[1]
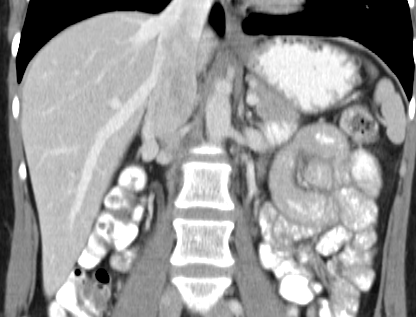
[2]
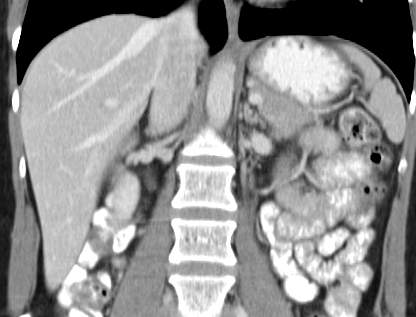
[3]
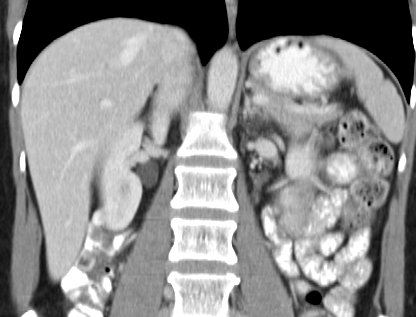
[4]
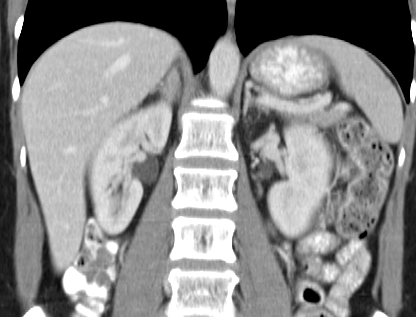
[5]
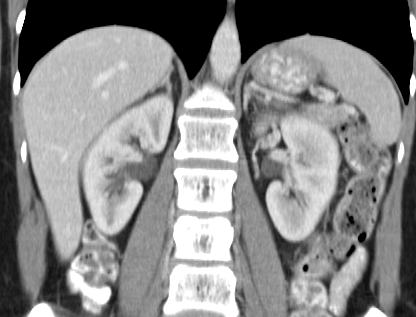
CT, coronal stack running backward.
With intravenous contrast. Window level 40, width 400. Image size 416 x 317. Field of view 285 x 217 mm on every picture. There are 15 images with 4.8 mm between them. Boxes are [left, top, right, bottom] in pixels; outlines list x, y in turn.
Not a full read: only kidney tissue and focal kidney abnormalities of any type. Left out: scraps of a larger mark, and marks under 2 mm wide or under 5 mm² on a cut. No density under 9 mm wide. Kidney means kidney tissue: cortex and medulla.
Right kidney: first seen on image 2. Left kidney: first seen on image 3. Image 3: left kidney [275, 138, 322, 229]. Images 1 to 5: no abnormality recorded.
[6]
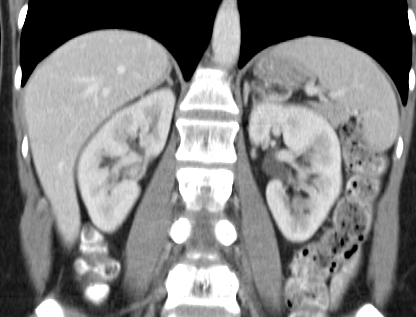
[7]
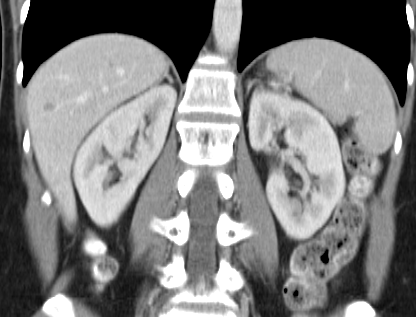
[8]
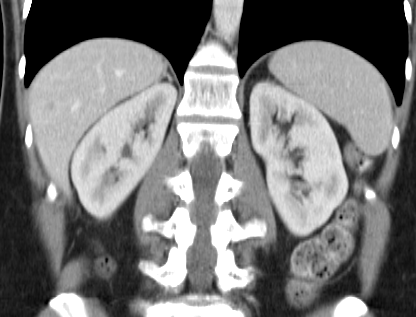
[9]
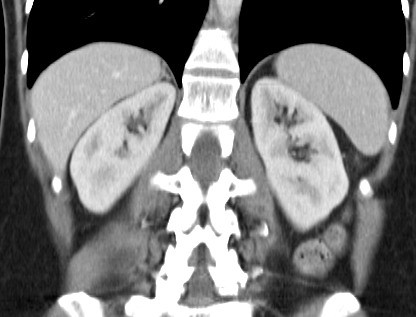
On image 7, right kidney [72, 81, 178, 229] and left kidney [246, 88, 347, 242].
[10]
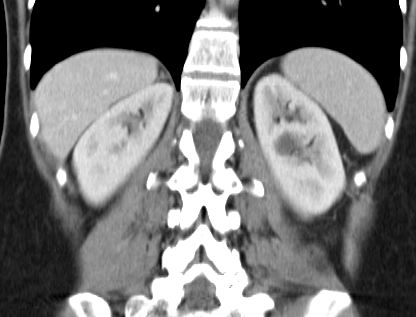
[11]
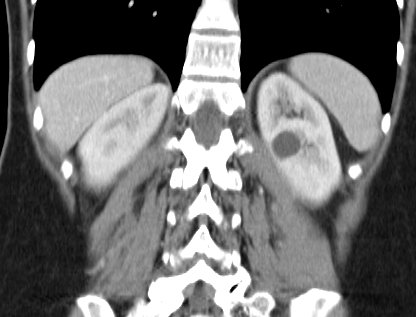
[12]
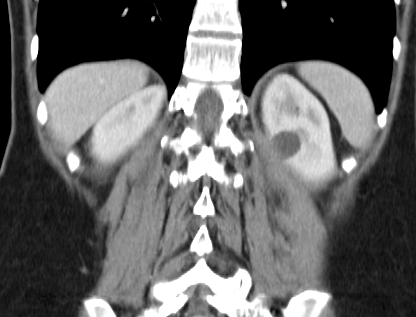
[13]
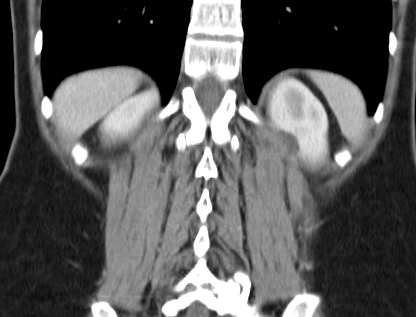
On image 10, right kidney [71, 79, 176, 206] and left kidney [251, 72, 347, 219]. The left kidney has an abnormality of 22 mm, posteromedial part, at the junction of the middle third and upper third, on images 10 to 13, widest on image 11 at [270, 128, 302, 162]; attenuation near 10 HU, close to water in density.
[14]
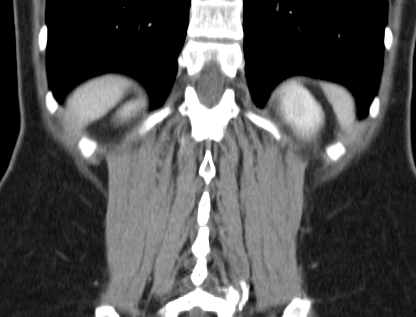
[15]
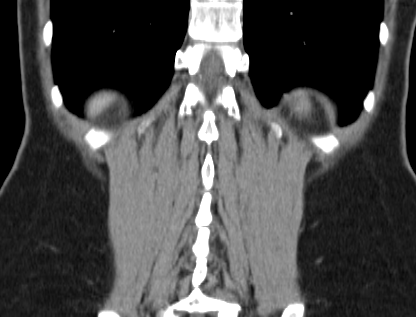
The left kidney ends on image 14. The right kidney ends on image 14.
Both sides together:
Right kidney: about 11.5 cm long, about 140 mL of kidney tissue, no marked abnormalities.
Left kidney: about 12 cm long, about 160 mL of kidney tissue, one marked abnormality.